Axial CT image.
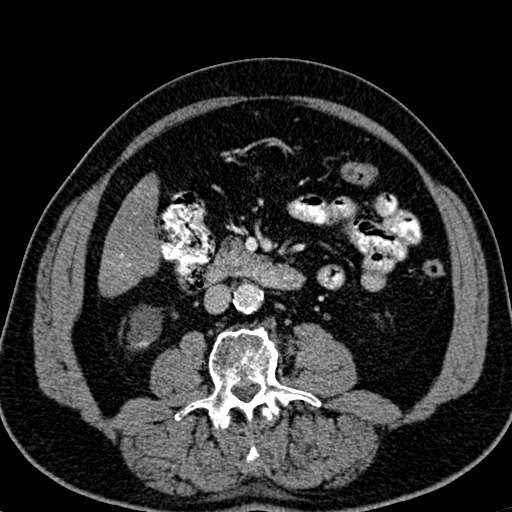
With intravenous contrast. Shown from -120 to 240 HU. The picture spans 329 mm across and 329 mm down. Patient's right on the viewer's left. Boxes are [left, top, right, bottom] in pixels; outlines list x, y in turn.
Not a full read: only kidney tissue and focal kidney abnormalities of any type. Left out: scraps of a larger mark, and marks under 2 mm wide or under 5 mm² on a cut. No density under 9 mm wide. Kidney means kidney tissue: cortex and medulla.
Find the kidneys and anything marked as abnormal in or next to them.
No right kidney tissue is outlined on this cut, only the abnormality. The left kidney is not seen on this cut.
2.7 x 2.3 cm abnormality of the right kidney, at [127, 305, 162, 345]; mean about 15 HU, close to water in density.